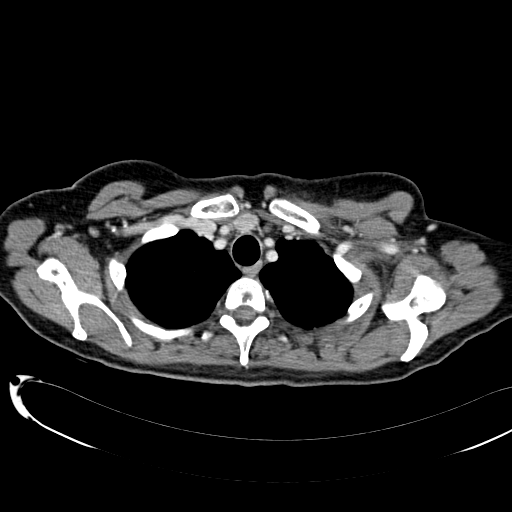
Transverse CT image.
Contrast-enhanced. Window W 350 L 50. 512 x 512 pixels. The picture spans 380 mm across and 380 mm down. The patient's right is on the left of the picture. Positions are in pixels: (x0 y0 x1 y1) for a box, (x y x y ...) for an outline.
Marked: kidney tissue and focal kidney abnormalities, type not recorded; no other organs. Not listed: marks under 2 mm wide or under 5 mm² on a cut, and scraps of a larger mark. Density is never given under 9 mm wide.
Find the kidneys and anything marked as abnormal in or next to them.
No kidney is on this slice, which lies about 23 cm above the level of the kidneys.